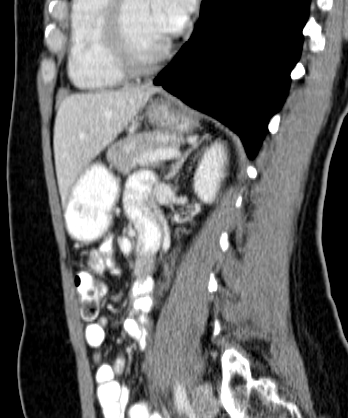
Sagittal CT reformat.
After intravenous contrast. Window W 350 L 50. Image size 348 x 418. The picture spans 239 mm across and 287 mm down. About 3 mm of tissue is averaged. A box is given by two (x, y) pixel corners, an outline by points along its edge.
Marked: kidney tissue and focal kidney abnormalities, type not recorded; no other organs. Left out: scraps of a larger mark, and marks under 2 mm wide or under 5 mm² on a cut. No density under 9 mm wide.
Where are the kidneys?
Left kidney tissue: outline (217, 142) (221, 142) (227, 146) (228, 160) (223, 172) (222, 186) (219, 192) (219, 196) (213, 203) (205, 204) (195, 195) (194, 192) (193, 187) (195, 171) (198, 163) (207, 149) (213, 143).
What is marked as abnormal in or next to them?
No abnormality is recorded in the left kidney on this cut.